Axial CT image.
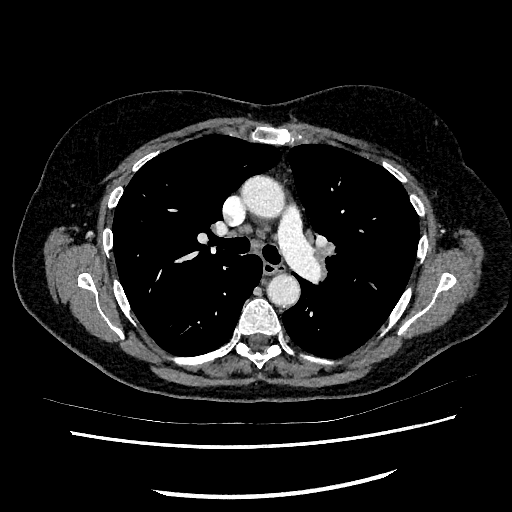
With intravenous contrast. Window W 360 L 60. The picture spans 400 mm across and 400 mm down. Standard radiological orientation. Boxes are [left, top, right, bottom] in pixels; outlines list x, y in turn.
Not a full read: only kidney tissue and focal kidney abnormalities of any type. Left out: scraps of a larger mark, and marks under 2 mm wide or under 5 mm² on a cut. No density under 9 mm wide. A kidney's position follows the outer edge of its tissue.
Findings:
No kidney is on this slice, which lies about 14 cm above the level of the kidneys.